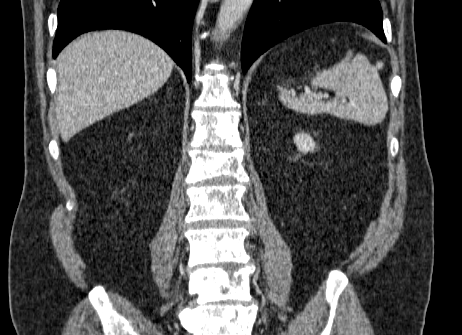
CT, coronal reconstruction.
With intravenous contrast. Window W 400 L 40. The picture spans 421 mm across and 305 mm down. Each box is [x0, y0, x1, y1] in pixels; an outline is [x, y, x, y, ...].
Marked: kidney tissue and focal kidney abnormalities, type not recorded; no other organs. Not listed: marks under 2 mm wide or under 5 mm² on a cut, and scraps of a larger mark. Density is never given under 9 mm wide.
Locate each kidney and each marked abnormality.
No right kidney on this image. Left kidney tissue: [290, 131, 318, 155].
No lesion is recorded in the left kidney on this cut.